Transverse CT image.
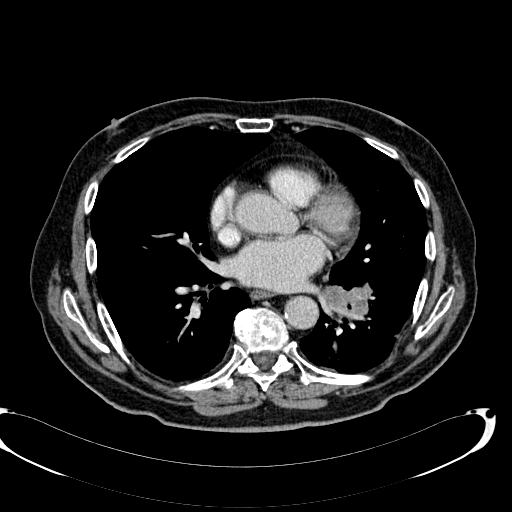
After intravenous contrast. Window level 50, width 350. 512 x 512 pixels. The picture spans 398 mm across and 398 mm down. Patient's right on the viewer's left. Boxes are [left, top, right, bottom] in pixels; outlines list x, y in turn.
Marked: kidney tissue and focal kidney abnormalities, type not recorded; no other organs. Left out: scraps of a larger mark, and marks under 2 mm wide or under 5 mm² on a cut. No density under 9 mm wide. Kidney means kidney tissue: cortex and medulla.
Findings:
No kidney is on this slice, which lies about 12 cm above the level of the kidneys.